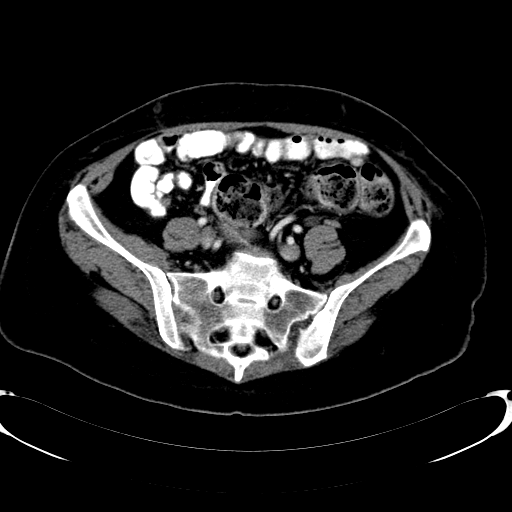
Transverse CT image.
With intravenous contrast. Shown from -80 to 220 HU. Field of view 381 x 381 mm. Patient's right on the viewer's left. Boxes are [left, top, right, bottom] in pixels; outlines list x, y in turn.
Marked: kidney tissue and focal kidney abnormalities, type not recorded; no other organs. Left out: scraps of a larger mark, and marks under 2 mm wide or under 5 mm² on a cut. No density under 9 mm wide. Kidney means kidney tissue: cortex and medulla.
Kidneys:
The slice lies below the level of the kidneys, by about 7 cm; no kidney tissue is cut.